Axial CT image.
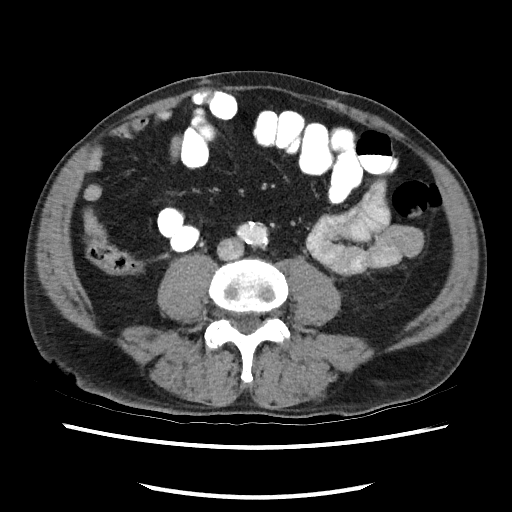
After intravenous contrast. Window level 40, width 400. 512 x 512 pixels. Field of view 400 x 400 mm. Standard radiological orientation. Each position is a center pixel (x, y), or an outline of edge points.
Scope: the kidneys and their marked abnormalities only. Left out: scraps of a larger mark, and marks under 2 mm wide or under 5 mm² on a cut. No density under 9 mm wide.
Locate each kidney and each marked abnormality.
No kidney is on this slice, which lies less than 3 cm below the level of the kidneys.